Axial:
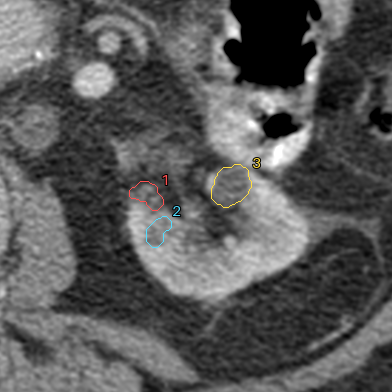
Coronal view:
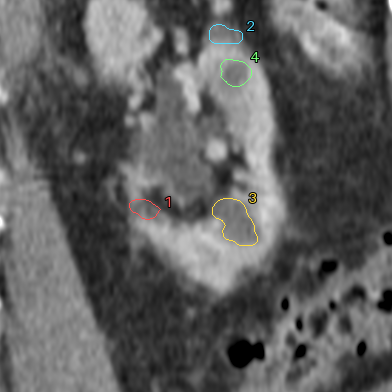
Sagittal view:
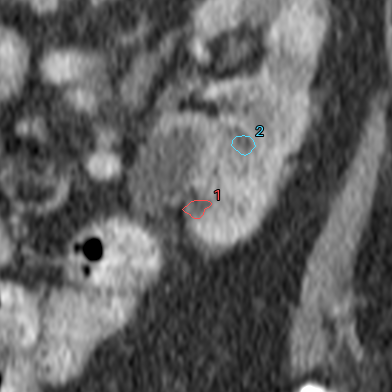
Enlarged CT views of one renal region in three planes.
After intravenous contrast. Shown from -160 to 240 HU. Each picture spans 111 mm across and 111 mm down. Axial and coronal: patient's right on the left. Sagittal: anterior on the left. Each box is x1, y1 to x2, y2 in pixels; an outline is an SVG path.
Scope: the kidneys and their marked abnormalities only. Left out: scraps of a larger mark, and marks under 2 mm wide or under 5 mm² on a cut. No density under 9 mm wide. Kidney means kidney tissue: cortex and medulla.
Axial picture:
Left kidney tissue: outline M248 172L278 186L290 206L301 215L302 224H307L310 239L296 264L278 274L257 278L255 283L240 289L235 297L226 300H197L194 297H183L180 292L171 291L163 283H158L147 267L142 265L136 247L128 239V231L125 228L128 204L135 200H146L153 209L162 207L179 218L198 240L204 243H223L230 237H237L242 229L245 219L244 213L240 209H232L231 204L240 200L247 193L250 187Z.
1. The left kidney has a focal abnormality of 10 mm, anteromedial part.
2. The left kidney has a focal abnormality of 9 mm, medial part.
3. Focal abnormality of the left kidney, anterior part, 12 mm, attenuation near 10 HU, close to water in density.
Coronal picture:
Left kidney tissue: in two parts, outline M92 0H137L150 17V26L144 33L141 57L138 61L130 63L121 74H107L97 62L85 24L86 14Z and outline M206 40L240 44L245 51L253 56L267 77L277 130L271 152V161L274 177L278 182L285 208L278 237L264 259L255 267L244 272L236 284L224 295H214L208 289L199 286L179 265L150 242L140 231L139 220L160 214L170 227L189 228L196 223L205 222L211 217H218L222 218L227 225L225 235L228 238L234 239L241 244H251L256 241L251 222L246 216L244 208L239 199L231 194V187L244 177V161L238 148L224 136L221 114L210 98L199 88L196 78L198 54Z.
1. The left kidney has a focal abnormality of 8 mm, medial part.
2. The left kidney has a focal abnormality of 9 mm, lateral part.
3. 15 mm focal abnormality of the left kidney, lower pole.
4. Focal abnormality of the left kidney, lateral part, 8 mm.
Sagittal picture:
Left kidney x1=186 y1=0 x2=332 y2=255 (cut off by the picture's edge).
1. 7 mm focal abnormality of the left kidney, anterior part.
2. The left kidney has a focal abnormality of 6 mm, interpolar region.
Axial x1=129 y1=181 x2=164 y2=211, coronal x1=129 y1=199 x2=161 y2=220 and sagittal x1=182 y1=200 x2=212 y2=219 show the same focal abnormality: left kidney, anteromedial part, at the junction of the lower pole and interpolar region, 9 x 7 x 5 mm (transverse x AP x craniocaudal).